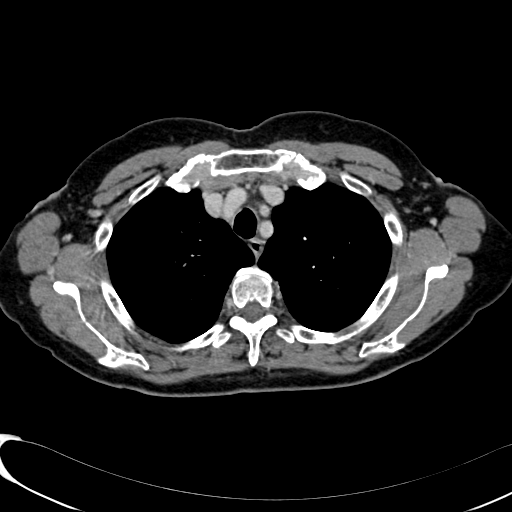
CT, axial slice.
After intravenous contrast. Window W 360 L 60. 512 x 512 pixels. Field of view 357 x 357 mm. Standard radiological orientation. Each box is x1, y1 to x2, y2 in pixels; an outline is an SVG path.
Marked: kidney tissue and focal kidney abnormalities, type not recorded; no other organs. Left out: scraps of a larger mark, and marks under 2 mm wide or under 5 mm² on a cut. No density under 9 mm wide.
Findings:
The slice lies above the level of the kidneys, by roughly 22 cm; no kidney tissue is cut.